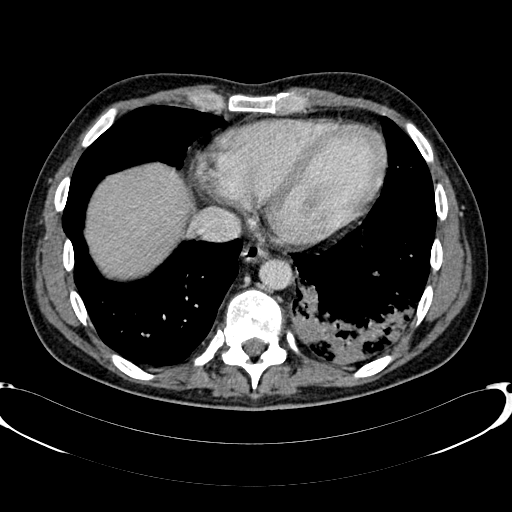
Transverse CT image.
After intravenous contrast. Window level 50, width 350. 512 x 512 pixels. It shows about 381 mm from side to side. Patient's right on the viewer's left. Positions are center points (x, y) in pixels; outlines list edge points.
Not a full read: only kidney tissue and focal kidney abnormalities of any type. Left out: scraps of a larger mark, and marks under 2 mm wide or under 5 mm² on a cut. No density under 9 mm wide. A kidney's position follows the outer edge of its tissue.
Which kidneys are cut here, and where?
The slice lies above the level of the kidneys, by roughly 6 cm; no kidney tissue is cut.
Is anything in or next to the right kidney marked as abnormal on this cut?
No.
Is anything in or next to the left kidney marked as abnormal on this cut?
No.